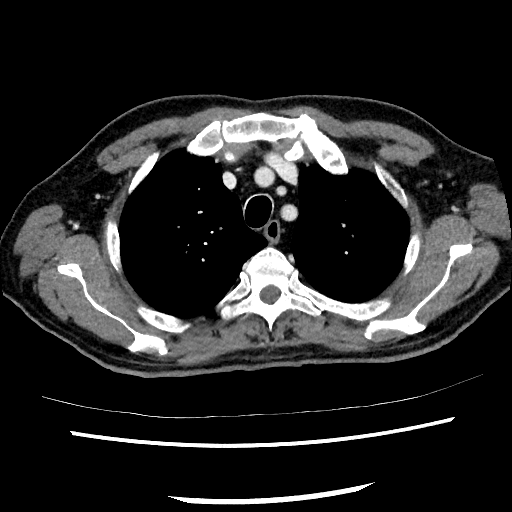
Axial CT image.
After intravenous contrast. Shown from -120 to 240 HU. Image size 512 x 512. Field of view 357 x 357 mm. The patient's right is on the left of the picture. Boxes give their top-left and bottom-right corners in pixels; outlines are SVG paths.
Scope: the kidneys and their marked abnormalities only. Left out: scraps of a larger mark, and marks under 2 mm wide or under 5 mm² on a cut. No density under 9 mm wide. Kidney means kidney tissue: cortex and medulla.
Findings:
No kidney is on this slice, which lies about 21 cm above the level of the kidneys.